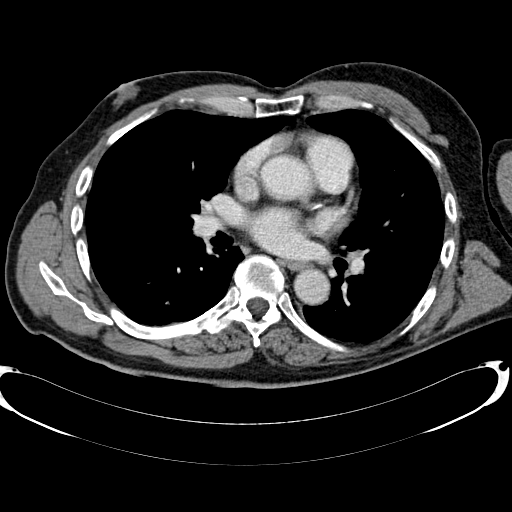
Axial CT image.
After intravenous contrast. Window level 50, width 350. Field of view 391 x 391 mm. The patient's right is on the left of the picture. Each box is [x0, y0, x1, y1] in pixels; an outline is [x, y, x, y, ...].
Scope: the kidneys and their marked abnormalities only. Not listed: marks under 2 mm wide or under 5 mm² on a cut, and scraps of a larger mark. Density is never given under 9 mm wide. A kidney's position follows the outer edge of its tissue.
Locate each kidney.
The slice lies above the level of the kidneys, by about 14 cm; no kidney tissue is cut.
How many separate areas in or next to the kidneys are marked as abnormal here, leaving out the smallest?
None.